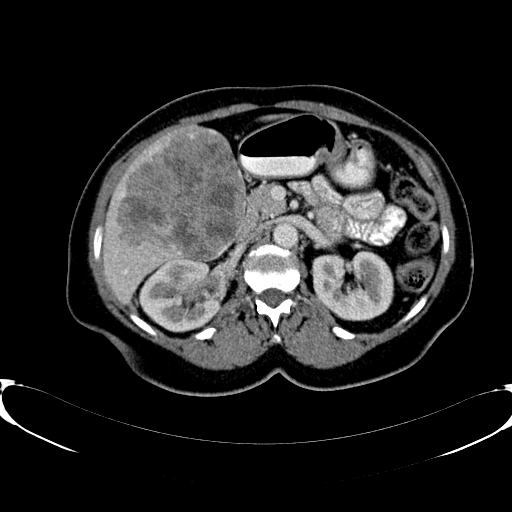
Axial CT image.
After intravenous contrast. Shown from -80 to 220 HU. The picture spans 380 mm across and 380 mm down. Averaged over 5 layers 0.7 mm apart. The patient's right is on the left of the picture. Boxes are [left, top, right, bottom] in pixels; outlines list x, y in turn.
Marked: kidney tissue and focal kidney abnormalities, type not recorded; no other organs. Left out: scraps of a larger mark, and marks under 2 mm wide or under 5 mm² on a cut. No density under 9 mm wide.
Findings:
Right kidney [137, 258, 226, 334], at the level of its interpolar region. Left kidney tissue: [311, 249, 395, 323].
[{"finding": "abnormality", "kidney": "right", "notes": "seen only at its margin on this cut", "location": "[172, 269, 182, 283]"}]
No abnormality is recorded in the left kidney on this cut.